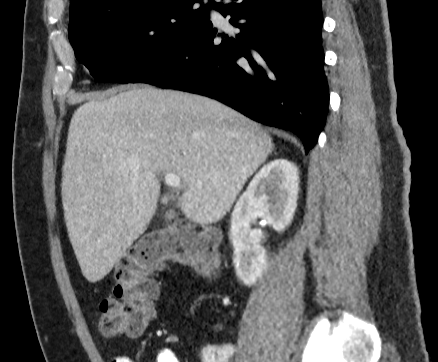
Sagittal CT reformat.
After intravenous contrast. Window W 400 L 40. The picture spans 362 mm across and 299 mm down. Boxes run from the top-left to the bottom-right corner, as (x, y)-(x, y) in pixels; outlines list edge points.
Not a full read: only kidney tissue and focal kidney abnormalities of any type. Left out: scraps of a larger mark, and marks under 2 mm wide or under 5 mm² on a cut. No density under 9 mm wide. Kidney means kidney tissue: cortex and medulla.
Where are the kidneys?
Right kidney tissue: (228, 157)-(301, 287).
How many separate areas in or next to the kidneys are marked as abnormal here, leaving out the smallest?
None.
No focal abnormality is marked in the right kidney on this image.